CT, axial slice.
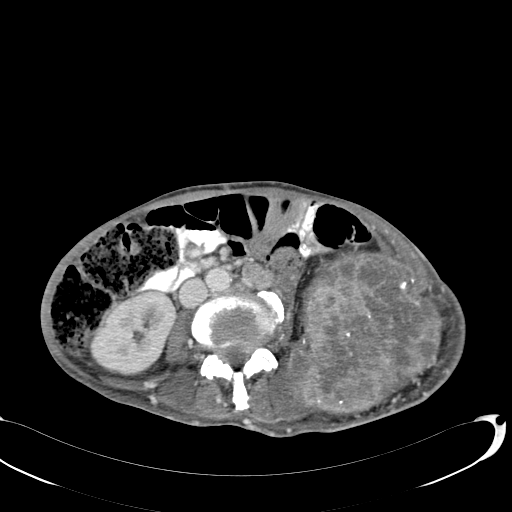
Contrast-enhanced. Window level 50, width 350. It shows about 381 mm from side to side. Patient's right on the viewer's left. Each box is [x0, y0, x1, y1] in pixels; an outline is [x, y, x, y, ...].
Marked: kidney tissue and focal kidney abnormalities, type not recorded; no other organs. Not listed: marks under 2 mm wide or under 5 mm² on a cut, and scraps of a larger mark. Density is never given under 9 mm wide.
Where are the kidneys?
Right kidney tissue: outline [146, 292, 165, 294, 163, 296, 170, 299, 175, 309, 175, 323, 163, 344, 159, 357, 146, 369, 134, 374, 122, 373, 101, 365, 95, 359, 92, 353, 92, 346, 94, 340, 105, 326, 106, 320, 116, 308]; the slice crosses its lower pole. The left kidney is absent.
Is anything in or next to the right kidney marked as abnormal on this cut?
No. The right kidney shows no marked focal abnormality here.
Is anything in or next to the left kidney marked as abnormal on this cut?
No.